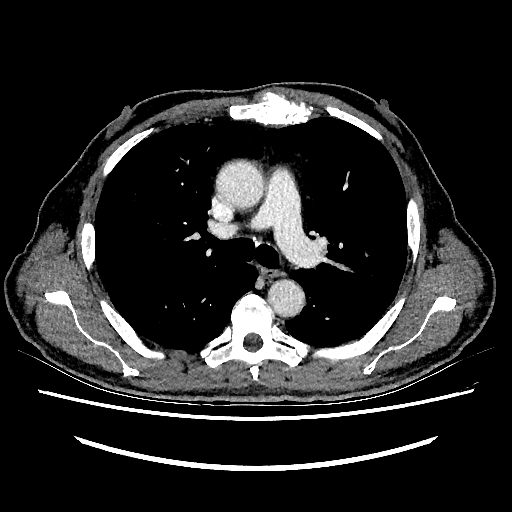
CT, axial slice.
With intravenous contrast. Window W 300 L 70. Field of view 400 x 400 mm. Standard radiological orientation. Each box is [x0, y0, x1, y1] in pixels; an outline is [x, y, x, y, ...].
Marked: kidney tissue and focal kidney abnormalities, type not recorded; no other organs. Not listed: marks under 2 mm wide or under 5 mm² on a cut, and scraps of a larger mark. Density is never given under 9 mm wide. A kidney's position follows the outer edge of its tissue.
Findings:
No kidney is on this slice, which lies roughly 14 cm above the level of the kidneys.